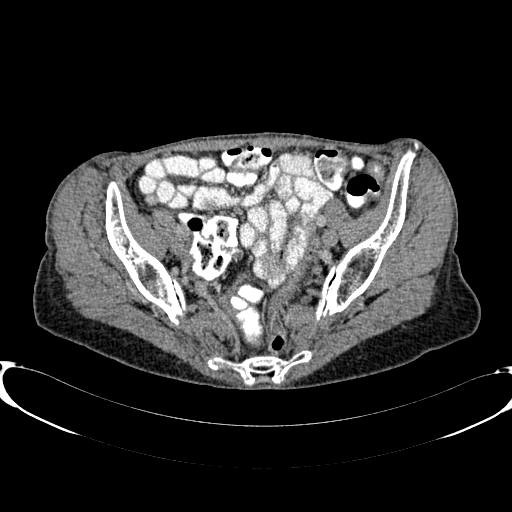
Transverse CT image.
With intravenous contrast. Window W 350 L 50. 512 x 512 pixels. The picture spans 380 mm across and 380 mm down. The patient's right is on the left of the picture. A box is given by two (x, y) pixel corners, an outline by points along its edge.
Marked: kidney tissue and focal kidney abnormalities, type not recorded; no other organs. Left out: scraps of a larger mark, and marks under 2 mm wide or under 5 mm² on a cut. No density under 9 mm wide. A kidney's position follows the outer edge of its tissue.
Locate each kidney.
No kidney is on this slice, which lies roughly 8 cm below the level of the kidneys.
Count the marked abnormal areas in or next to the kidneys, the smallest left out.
None.